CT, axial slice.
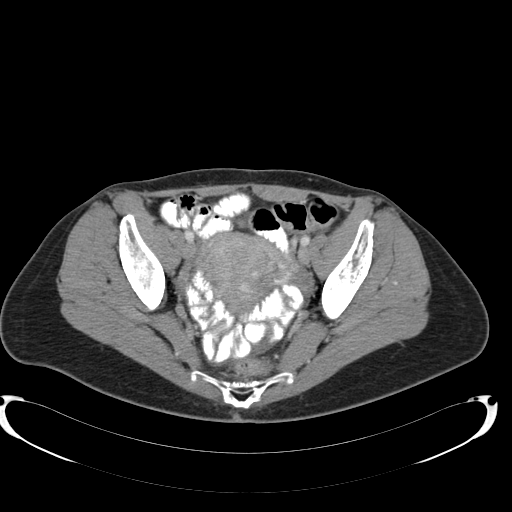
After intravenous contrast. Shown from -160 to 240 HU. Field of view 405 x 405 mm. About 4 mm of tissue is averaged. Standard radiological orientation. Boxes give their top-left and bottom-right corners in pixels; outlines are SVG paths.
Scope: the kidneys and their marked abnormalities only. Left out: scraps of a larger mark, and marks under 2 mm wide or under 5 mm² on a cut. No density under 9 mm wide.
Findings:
No kidney is on this slice, which lies roughly 13 cm below the level of the kidney.